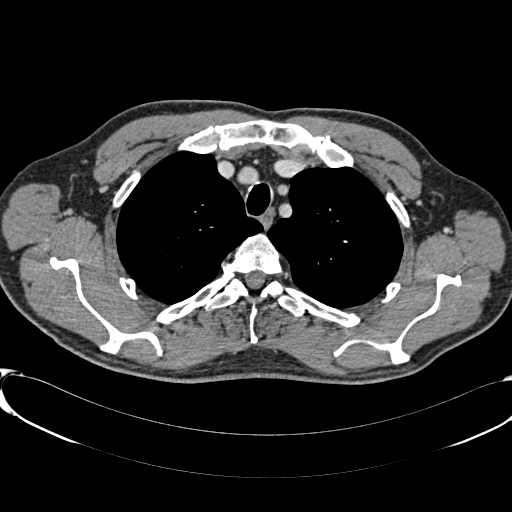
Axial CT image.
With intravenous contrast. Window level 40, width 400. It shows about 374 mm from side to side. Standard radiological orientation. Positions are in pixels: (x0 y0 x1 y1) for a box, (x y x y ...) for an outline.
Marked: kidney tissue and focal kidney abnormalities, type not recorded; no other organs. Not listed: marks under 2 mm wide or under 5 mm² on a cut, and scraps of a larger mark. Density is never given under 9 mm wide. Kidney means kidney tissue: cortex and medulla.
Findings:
The slice lies above the level of the kidneys, by roughly 22 cm; no kidney tissue is cut.